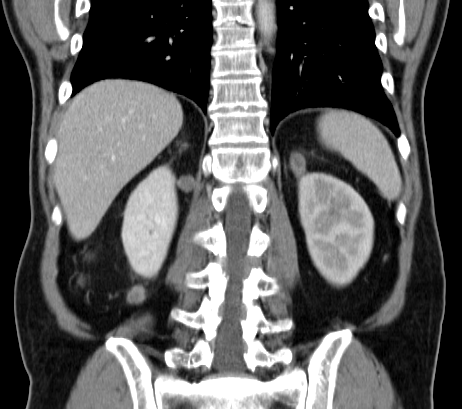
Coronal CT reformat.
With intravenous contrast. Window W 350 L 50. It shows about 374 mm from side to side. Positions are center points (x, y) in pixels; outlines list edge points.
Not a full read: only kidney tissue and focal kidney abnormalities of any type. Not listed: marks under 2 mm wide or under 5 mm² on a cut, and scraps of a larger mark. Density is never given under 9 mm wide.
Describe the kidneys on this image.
Right kidney tissue: outline (160, 168) (168, 169) (175, 180) (176, 225) (164, 260) (160, 266) (158, 273) (154, 277) (144, 277) (133, 268) (126, 253) (122, 237) (123, 222) (129, 200) (142, 180) (146, 179) (154, 171). Left kidney tissue: outline (307, 172) (323, 172) (330, 176) (334, 176) (345, 183) (348, 183) (363, 198) (374, 219) (374, 243) (372, 246) (372, 251) (368, 262) (354, 280) (343, 287) (338, 287) (328, 282) (319, 273) (308, 251) (305, 233) (300, 220) (298, 203) (298, 179).
The left kidney shows no marked abnormality here.